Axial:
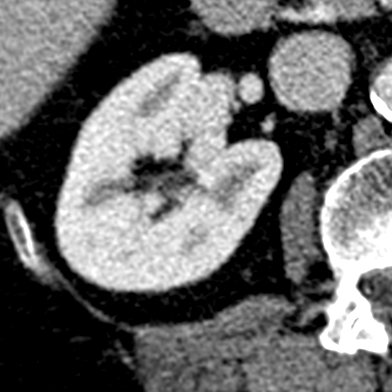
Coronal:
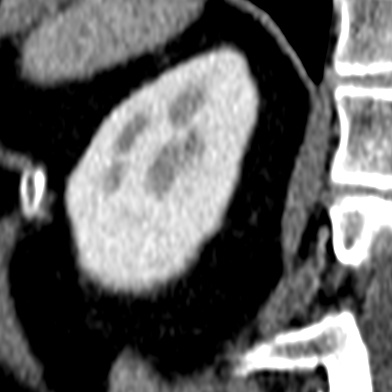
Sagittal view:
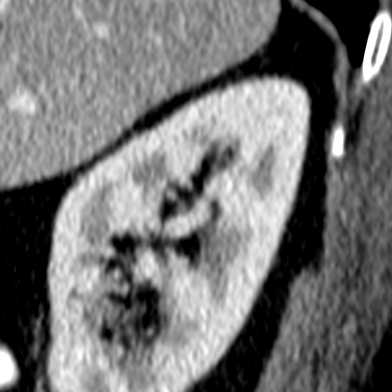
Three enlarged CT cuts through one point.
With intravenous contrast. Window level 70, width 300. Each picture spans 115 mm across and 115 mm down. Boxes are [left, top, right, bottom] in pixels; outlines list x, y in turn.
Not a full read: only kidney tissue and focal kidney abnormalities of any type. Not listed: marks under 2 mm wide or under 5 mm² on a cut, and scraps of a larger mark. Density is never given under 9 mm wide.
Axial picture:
Right kidney tissue: outline [172, 53, 186, 53, 189, 58, 197, 61, 197, 104, 190, 111, 185, 121, 179, 153, 176, 156, 165, 156, 160, 159, 147, 159, 139, 162, 133, 173, 133, 191, 140, 198, 153, 198, 158, 203, 158, 211, 154, 215, 156, 216, 165, 216, 172, 211, 177, 211, 182, 206, 182, 201, 187, 199, 187, 191, 190, 187, 192, 171, 195, 167, 199, 164, 204, 164, 222, 146, 235, 146, 245, 143, 249, 138, 260, 138, 264, 143, 270, 144, 278, 150, 280, 157, 278, 181, 275, 187, 270, 190, 262, 208, 257, 210, 254, 221, 247, 228, 241, 242, 238, 242, 234, 251, 220, 265, 209, 271, 208, 275, 191, 281, 181, 281, 178, 286, 171, 286, 168, 289, 113, 289, 110, 286, 102, 286, 99, 281, 89, 281, 84, 278, 68, 262, 68, 258, 63, 254, 60, 246, 57, 211, 60, 206, 60, 191, 63, 186, 63, 180, 68, 177, 70, 158, 73, 154, 73, 147, 78, 144, 81, 128, 88, 121, 94, 108, 118, 84, 125, 79, 131, 78, 136, 71, 141, 71, 147, 63, 152, 63, 159, 58, 169, 58]; the slice crosses its mid portion.
The right kidney shows no marked focal lesion here.
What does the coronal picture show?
Right kidney tissue: outline [216, 48, 233, 48, 237, 51, 251, 71, 257, 91, 257, 118, 251, 138, 244, 148, 241, 159, 241, 172, 236, 180, 233, 196, 223, 210, 219, 226, 203, 244, 189, 266, 183, 269, 177, 277, 170, 278, 150, 288, 106, 288, 96, 278, 91, 277, 84, 271, 78, 245, 74, 240, 73, 229, 68, 215, 68, 188, 73, 169, 80, 163, 81, 156, 91, 141, 97, 136, 104, 121, 111, 117, 112, 111, 119, 104, 130, 98, 137, 89, 143, 88, 158, 78, 167, 69, 173, 68, 190, 58, 196, 58, 203, 53, 209, 53].
No focal abnormality is marked in the right kidney on this image.
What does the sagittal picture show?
Right kidney tissue: outline [255, 79, 281, 79, 303, 90, 309, 100, 310, 122, 307, 143, 302, 148, 302, 162, 297, 178, 296, 195, 291, 201, 289, 214, 281, 230, 276, 251, 269, 262, 266, 277, 257, 290, 254, 305, 247, 312, 241, 329, 227, 346, 224, 355, 216, 362, 209, 374, 204, 379, 196, 382, 186, 391, 53, 391, 49, 373, 49, 357, 53, 337, 50, 318, 50, 253, 53, 244, 53, 232, 63, 201, 84, 175, 98, 165, 106, 156, 113, 154, 127, 142, 138, 139, 149, 130, 156, 129, 180, 110, 186, 109, 196, 100, 206, 98, 215, 90, 231, 88, 245, 81] (cut off by the picture's edge).
The right kidney shows no marked focal lesion here.